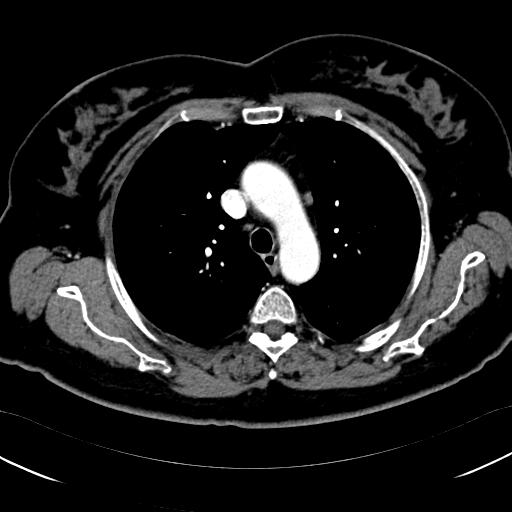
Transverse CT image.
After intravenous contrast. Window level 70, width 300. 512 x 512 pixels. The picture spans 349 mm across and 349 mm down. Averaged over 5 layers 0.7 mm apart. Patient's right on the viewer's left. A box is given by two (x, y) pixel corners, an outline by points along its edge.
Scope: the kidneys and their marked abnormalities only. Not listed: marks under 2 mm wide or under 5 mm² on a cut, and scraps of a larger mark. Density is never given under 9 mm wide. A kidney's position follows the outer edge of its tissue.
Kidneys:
The slice lies above the level of the kidneys, by about 15 cm; no kidney tissue is cut.